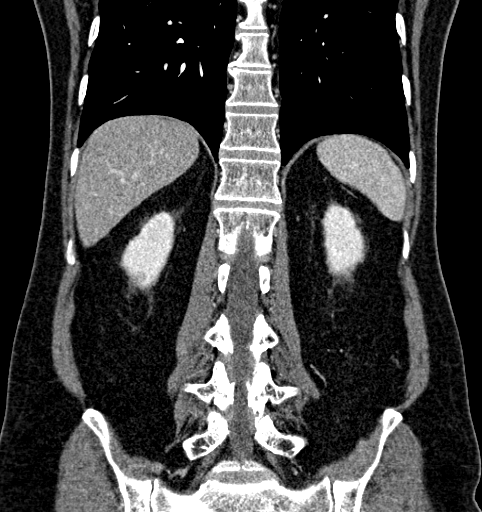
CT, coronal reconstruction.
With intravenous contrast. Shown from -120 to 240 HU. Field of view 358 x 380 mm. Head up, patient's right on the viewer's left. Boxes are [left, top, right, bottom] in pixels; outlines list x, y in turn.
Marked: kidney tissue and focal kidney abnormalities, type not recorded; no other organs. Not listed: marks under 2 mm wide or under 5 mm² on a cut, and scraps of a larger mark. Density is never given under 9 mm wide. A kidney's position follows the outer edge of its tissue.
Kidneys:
Right kidney tissue: outline [159, 214, 168, 214, 173, 218, 173, 236, 171, 238, 170, 251, 166, 257, 162, 269, 154, 282, 145, 286, 136, 277, 131, 275, 125, 266, 124, 254, 131, 241, 140, 234, 147, 222]. Left kidney tissue: outline [332, 205, 337, 205, 349, 211, 355, 218, 357, 226, 360, 229, 364, 240, 364, 256, 353, 270, 349, 273, 338, 273, 334, 271, 329, 265, 329, 256, 328, 250, 326, 248, 324, 221, 326, 212].
No abnormality is recorded in either kidney on this cut.